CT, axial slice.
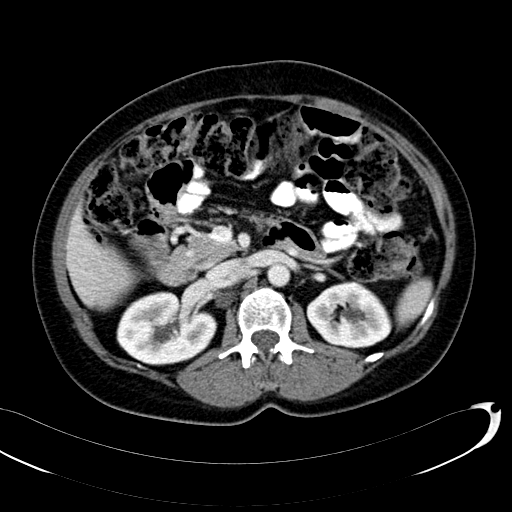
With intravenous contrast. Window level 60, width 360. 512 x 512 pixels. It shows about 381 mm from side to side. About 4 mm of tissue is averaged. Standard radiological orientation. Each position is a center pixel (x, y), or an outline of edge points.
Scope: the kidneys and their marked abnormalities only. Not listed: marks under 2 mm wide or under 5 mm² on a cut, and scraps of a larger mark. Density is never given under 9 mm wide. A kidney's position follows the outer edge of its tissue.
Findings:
Right kidney tissue: outline (159, 293) (173, 294) (177, 298) (177, 310) (175, 316) (171, 321) (168, 321) (167, 324) (153, 326) (155, 327) (155, 338) (157, 340) (162, 341) (168, 340) (180, 331) (181, 327) (183, 326) (184, 320) (190, 320) (191, 317) (196, 313) (207, 313) (214, 318) (216, 328) (210, 343) (203, 351) (197, 353) (195, 356) (190, 357) (189, 359) (186, 359) (184, 361) (174, 361) (173, 363) (165, 364) (151, 364) (144, 363) (143, 361) (134, 359) (127, 351) (125, 351) (121, 347) (120, 342) (118, 341) (118, 327) (120, 326) (121, 318) (126, 310) (130, 305) (140, 300) (141, 298), cut through its interpolar region. Left kidney tissue: outline (347, 282) (356, 282) (357, 284) (364, 286) (365, 288) (370, 290) (375, 296) (378, 297) (378, 299) (382, 302) (384, 308) (386, 309) (387, 315) (390, 318) (391, 329) (390, 333) (378, 343) (369, 345) (368, 347) (356, 348) (331, 344) (328, 343) (310, 323) (307, 316) (307, 306) (310, 302) (315, 300) (324, 290) (331, 288) (332, 286) (346, 284).
No lesion is recorded in either kidney on this cut.